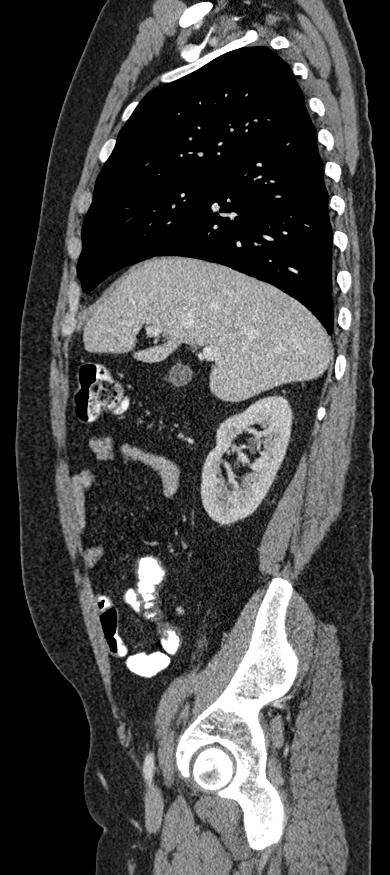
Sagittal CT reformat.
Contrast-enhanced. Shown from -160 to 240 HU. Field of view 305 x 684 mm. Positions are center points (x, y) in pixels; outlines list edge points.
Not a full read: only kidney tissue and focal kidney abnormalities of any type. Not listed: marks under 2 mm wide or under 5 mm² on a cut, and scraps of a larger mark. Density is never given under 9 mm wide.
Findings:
Right kidney tissue: outline (268, 397) (284, 398) (290, 405) (291, 411) (293, 413) (290, 441) (287, 445) (283, 461) (274, 477) (274, 481) (270, 486) (268, 493) (265, 495) (264, 499) (261, 501) (256, 511) (249, 517) (241, 519) (231, 525) (219, 525) (209, 516) (202, 501) (201, 484) (206, 458) (217, 444) (218, 429) (224, 421) (232, 416) (243, 412) (254, 403).
No focal lesion is recorded in the right kidney on this cut.